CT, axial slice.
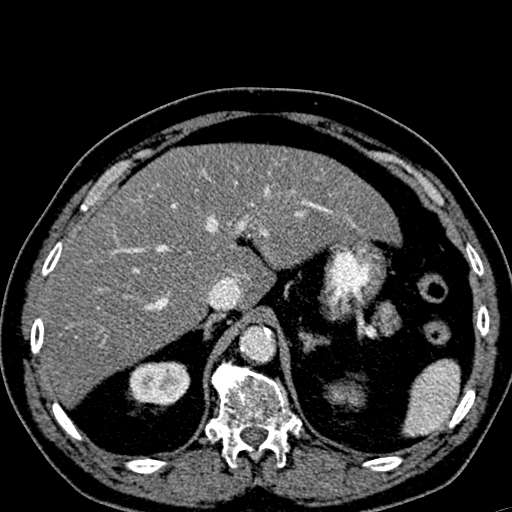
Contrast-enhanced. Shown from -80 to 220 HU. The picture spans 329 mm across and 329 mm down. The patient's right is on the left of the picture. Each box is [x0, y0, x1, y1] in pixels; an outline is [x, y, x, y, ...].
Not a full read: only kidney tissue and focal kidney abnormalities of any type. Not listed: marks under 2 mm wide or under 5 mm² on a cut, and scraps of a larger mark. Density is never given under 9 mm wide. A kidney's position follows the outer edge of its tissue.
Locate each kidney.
Right kidney tissue: [126, 360, 191, 405], at the level of its upper pole. Left kidney tissue: [326, 379, 369, 409], at the level of its upper pole.
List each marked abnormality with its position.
No focal abnormality is marked in either kidney on this image.